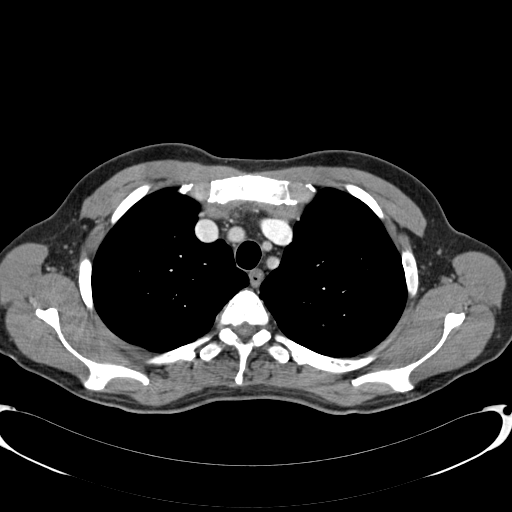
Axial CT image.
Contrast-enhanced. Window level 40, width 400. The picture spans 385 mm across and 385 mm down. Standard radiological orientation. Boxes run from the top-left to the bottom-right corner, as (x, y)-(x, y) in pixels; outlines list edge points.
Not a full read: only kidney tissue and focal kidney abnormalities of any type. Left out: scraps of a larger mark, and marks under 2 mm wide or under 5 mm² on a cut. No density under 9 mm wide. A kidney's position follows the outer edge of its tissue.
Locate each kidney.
This slice is about 26 cm above the level of the kidneys and shows no kidney.
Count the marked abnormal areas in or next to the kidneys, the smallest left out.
None.